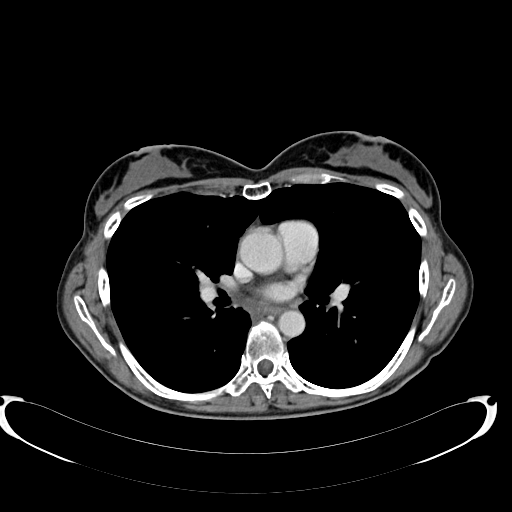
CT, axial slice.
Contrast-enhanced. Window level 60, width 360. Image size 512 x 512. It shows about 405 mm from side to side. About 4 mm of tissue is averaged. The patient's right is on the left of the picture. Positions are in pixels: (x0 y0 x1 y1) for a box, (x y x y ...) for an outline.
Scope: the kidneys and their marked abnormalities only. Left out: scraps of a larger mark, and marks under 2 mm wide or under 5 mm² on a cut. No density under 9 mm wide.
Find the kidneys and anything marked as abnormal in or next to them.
The slice lies above the level of the kidney, by roughly 14 cm; no kidney tissue is cut.